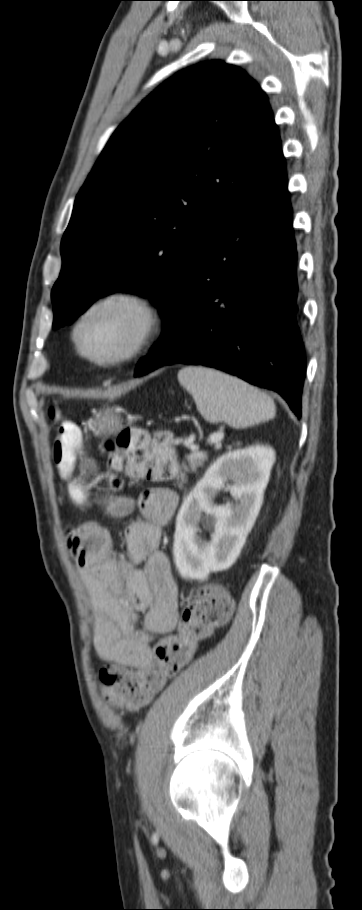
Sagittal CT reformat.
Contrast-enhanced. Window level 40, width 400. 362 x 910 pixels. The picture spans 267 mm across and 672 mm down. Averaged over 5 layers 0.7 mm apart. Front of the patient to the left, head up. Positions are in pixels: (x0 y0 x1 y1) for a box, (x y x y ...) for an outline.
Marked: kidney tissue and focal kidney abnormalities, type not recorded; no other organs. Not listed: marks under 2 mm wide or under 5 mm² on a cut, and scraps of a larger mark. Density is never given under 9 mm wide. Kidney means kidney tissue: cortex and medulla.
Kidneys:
Left kidney (171 442 277 582).
No focal abnormality is recorded in the left kidney on this cut.